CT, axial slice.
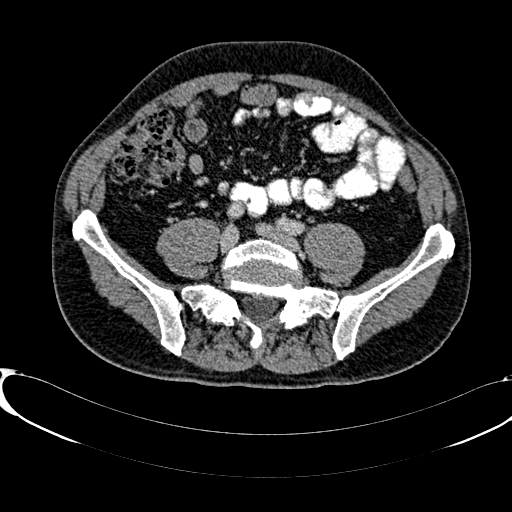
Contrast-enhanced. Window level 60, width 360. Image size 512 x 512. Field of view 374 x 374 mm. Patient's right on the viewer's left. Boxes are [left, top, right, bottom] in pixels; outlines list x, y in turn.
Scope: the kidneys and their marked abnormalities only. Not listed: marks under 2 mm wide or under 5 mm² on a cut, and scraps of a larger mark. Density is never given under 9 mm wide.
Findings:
No kidney is on this slice, which lies roughly 6 cm below the level of the kidneys.